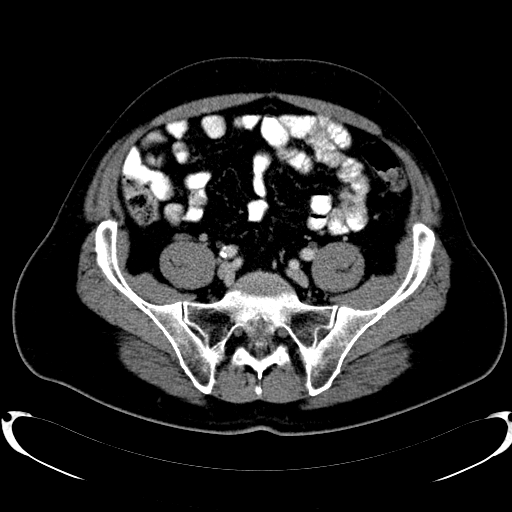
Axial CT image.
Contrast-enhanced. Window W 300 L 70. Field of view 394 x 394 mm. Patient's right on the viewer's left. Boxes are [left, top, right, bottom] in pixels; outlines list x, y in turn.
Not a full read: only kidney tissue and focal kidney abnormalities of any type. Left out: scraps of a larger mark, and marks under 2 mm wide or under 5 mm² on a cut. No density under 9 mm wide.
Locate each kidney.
This slice is about 8 cm below the level of the kidneys and shows no kidney.
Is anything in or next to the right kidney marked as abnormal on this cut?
No.
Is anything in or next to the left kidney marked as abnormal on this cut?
No.